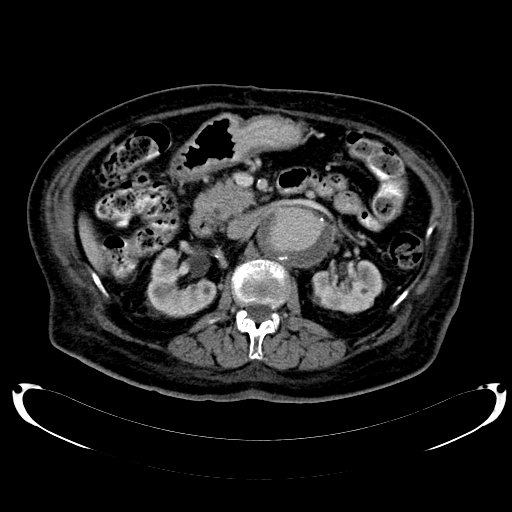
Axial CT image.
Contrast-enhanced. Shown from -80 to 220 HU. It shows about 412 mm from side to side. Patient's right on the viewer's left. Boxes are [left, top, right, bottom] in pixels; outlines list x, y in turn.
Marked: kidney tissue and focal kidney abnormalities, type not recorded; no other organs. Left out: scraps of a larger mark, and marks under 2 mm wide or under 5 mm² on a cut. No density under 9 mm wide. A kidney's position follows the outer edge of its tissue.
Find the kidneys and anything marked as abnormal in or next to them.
Right kidney tissue: outline [167, 249, 173, 249, 177, 256, 176, 268, 178, 276, 175, 284, 178, 287, 192, 287, 202, 281, 209, 281, 215, 285, 216, 294, 214, 299, 200, 312, 187, 316, 170, 316, 160, 311, 152, 304, 148, 295, 152, 269, 156, 259, 160, 254], at the level of its mid portion. Left kidney tissue: [310, 258, 385, 315], at the level of its mid portion.
Focal abnormality of the right kidney, posterolateral part, 21 x 11 mm, at [144, 296, 168, 320]; mean about -10 HU, darker than the nearby kidney tissue (about 115 HU).
Focal abnormality of the right kidney, lateral part, 8 x 7 mm, at [153, 286, 164, 298].
The right kidney has a focal abnormality of 6 x 4 mm, anterior part, at [161, 257, 170, 264].
Focal abnormality of the right kidney, medial part, 8 x 8 mm, at [201, 284, 212, 296].
The left kidney has a focal abnormality of 6 x 6 mm, medial part, at [313, 295, 323, 305].
The left kidney has a focal abnormality of 6 x 4 mm, lateral part, at [360, 287, 369, 294].